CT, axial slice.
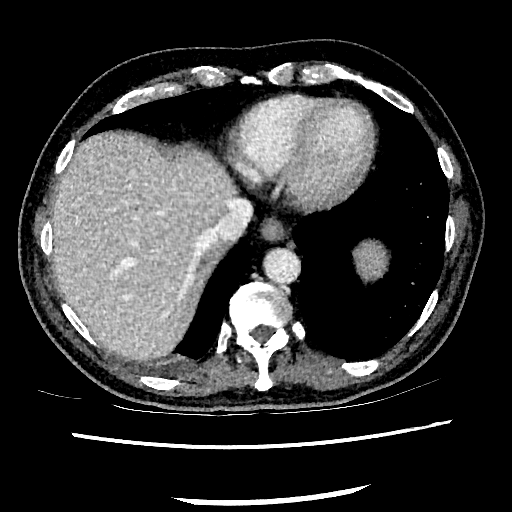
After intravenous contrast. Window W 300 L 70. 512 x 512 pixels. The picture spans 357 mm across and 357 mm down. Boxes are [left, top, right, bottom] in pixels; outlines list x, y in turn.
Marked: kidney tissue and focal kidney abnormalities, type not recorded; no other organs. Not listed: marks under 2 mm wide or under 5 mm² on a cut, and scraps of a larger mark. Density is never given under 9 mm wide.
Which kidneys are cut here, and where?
No kidney is on this slice, which lies roughly 4 cm above the level of the kidneys.
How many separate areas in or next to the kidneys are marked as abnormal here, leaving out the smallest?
None.